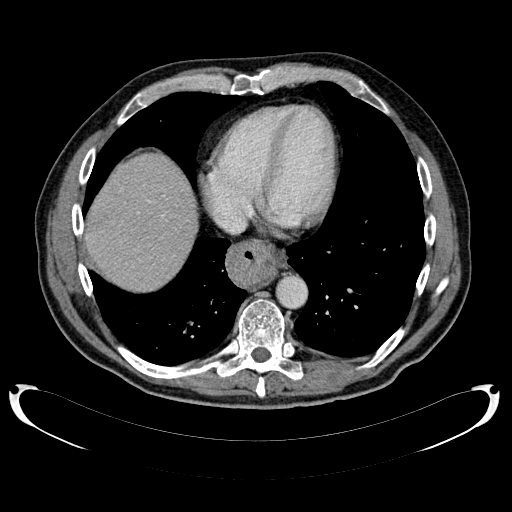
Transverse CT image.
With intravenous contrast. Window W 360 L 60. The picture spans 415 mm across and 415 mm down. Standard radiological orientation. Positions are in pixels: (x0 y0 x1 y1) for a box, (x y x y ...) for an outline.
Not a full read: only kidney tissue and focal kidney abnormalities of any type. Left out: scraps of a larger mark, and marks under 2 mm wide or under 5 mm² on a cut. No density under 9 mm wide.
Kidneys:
The slice lies above the level of the kidneys, by roughly 8 cm; no kidney tissue is cut.